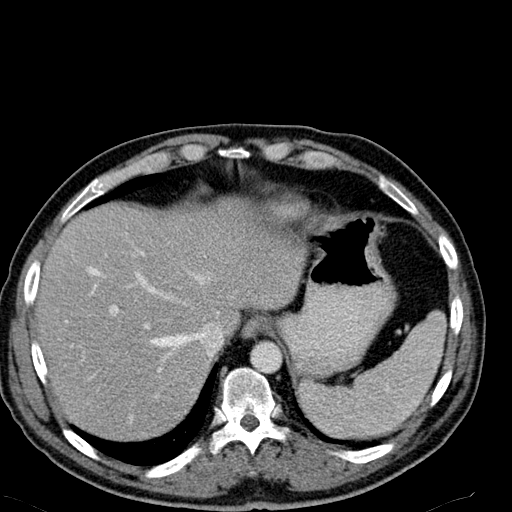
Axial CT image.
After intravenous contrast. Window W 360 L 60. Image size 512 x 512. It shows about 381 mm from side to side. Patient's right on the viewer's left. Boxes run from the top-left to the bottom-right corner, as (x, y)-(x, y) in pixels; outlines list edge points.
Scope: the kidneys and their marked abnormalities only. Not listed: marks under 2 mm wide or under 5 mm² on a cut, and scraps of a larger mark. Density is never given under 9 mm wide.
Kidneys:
The slice lies above the level of the kidneys, by about 5 cm; no kidney tissue is cut.